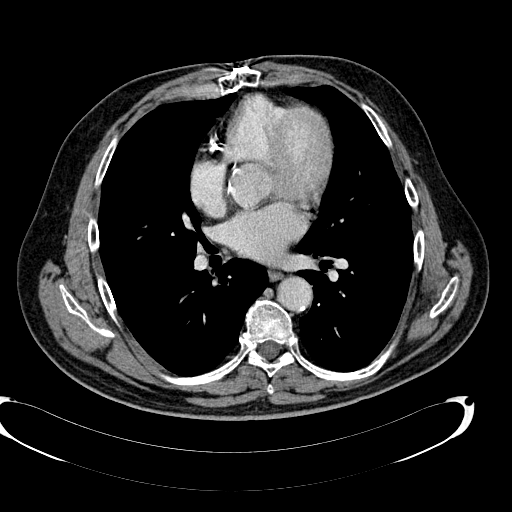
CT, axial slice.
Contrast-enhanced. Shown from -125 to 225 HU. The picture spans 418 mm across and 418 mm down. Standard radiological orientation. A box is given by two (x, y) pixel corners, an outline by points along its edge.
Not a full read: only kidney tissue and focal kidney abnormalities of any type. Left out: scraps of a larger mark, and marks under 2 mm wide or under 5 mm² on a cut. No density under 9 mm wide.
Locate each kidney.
No kidney is on this slice, which lies roughly 13 cm above the level of the kidneys.
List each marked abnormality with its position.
None.